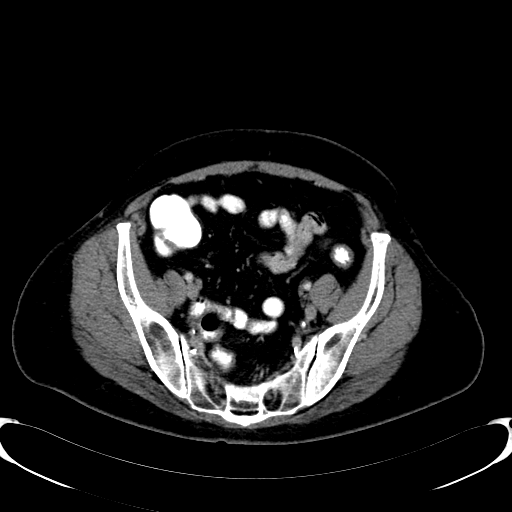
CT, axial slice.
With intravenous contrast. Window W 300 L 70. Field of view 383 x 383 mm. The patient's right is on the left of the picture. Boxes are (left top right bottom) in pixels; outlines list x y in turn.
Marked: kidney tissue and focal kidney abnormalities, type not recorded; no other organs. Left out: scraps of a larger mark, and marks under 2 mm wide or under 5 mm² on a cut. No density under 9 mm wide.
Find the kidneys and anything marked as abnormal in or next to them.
This slice is about 9 cm below the level of the kidneys and shows no kidney.